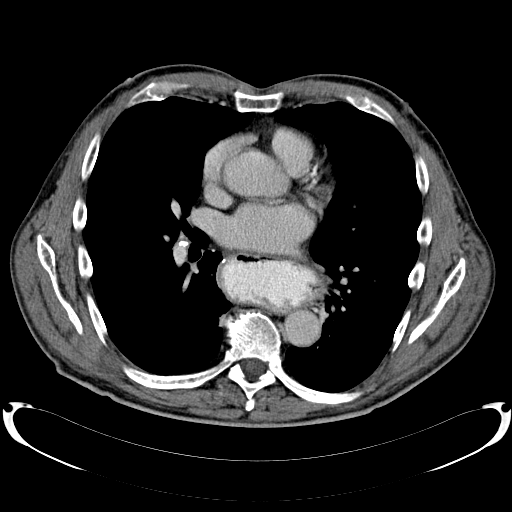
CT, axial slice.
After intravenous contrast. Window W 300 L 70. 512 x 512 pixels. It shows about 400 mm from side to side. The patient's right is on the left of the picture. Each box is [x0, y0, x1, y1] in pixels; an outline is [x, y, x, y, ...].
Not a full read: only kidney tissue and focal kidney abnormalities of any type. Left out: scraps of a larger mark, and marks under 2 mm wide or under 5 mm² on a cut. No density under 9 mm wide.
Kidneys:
No kidney is on this slice, which lies roughly 7 cm above the level of the kidneys.